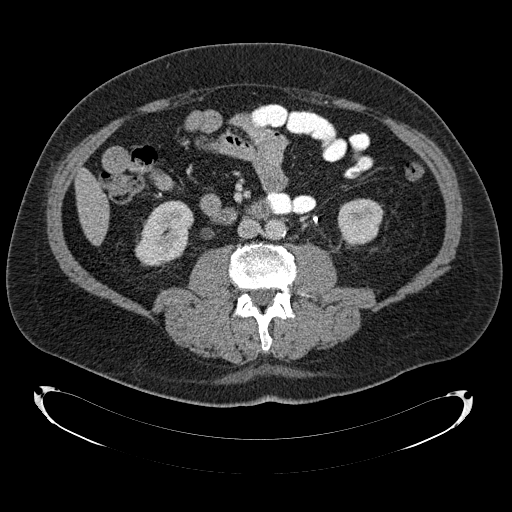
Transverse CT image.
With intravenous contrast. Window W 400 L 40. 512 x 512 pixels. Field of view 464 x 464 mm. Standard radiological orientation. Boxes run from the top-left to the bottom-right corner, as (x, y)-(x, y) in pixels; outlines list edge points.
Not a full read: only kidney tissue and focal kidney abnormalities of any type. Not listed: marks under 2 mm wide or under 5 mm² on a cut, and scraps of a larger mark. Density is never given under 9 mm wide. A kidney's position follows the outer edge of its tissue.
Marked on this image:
Right kidney tissue: (134, 199)-(195, 267); the slice crosses its lower pole. Left kidney tissue: (337, 197)-(386, 247).
No focal abnormality is marked in either kidney on this image.